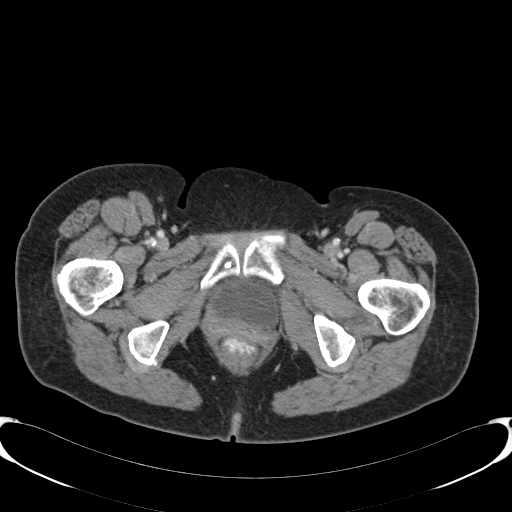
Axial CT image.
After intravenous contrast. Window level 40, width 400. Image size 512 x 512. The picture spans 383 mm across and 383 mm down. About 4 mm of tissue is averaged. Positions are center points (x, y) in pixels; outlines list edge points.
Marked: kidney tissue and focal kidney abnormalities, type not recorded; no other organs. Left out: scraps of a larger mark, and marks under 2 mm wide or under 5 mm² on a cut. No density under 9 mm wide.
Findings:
The slice lies below the level of the kidneys, by about 19 cm; no kidney tissue is cut.